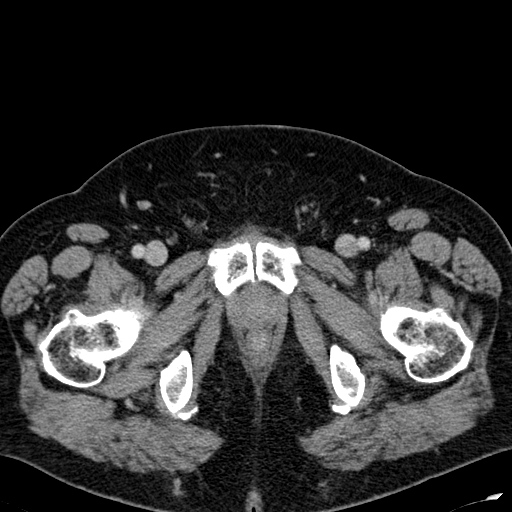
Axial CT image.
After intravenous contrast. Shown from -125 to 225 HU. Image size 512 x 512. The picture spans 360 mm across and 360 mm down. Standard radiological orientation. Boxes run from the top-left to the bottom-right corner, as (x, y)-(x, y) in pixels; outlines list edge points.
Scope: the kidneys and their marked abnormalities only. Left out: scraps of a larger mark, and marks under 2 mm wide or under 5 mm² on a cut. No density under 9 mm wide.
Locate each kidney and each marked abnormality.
This slice is about 22 cm below the level of the kidneys and shows no kidney.